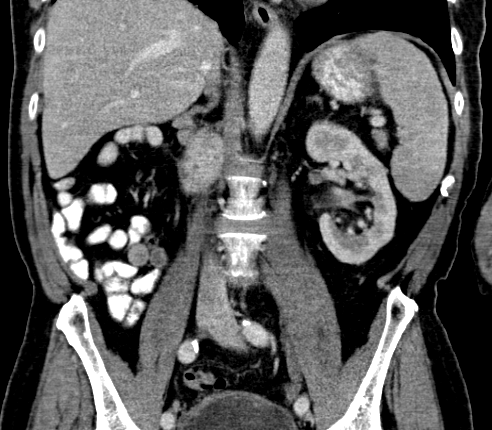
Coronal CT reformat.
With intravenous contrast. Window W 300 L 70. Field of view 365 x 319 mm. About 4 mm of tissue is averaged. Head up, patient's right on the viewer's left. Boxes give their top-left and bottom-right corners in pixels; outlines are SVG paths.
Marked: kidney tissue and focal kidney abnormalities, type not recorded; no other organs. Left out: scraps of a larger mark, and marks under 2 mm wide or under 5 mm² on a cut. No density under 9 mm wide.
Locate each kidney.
Right kidney tissue: outline M207 128L213 129L221 138L226 153V160L218 170L214 183L209 191L191 193L185 190L179 169L185 157L190 141L196 132Z, as outlined; it is close to the midline and possibly not kidney. Left kidney tissue: outline M316 123L335 124L353 133L360 139L369 151L382 163L387 171V175L396 204V221L394 236L382 249L379 250L372 258L363 264H346L341 262L333 255L326 245L322 236L320 229V219L322 215L325 213H330L336 220L337 226L344 233L359 235L364 229L372 225L373 196L367 186L362 181H355L347 174L343 165L340 162L334 160L318 162L309 156L306 147V138L313 125Z.
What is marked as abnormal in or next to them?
No focal abnormality is marked in either kidney on this image.